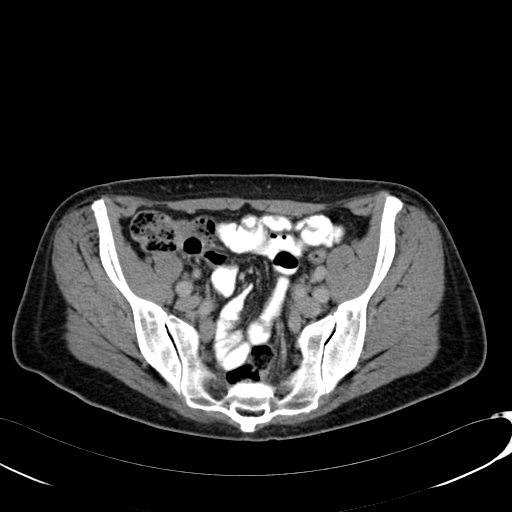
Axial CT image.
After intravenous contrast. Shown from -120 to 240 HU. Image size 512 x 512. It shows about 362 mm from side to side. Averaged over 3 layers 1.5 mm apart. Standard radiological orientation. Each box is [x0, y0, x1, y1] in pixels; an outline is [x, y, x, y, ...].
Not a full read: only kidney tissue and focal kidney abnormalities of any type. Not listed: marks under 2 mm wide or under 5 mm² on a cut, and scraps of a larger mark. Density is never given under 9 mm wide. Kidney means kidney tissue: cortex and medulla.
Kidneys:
The slice lies below the level of the kidneys, by about 11 cm; no kidney tissue is cut.